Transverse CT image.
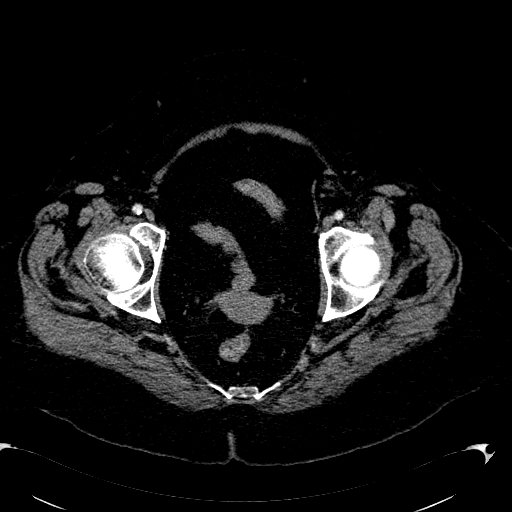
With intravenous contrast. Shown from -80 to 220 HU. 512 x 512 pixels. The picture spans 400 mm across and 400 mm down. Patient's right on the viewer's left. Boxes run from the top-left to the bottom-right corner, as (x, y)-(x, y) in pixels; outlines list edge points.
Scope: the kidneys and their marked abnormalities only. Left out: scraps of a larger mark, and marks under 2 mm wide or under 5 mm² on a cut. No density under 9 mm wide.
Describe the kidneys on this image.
No kidney is on this slice, which lies roughly 16 cm below the level of the kidneys.